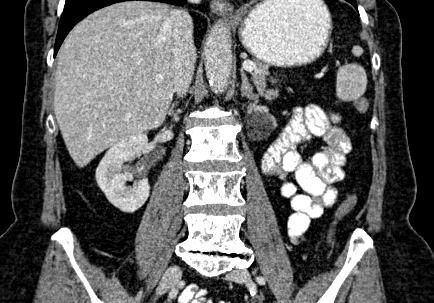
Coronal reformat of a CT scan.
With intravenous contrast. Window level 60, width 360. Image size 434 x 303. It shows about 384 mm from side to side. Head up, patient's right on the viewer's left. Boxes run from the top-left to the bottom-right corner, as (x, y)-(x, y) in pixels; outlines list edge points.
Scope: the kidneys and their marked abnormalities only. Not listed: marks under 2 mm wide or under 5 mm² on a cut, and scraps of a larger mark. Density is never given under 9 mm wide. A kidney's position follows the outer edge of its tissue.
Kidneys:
Right kidney (94, 131)-(151, 214). Only the very edge of the left kidney is cut.
No focal abnormality is marked in the right kidney on this image.